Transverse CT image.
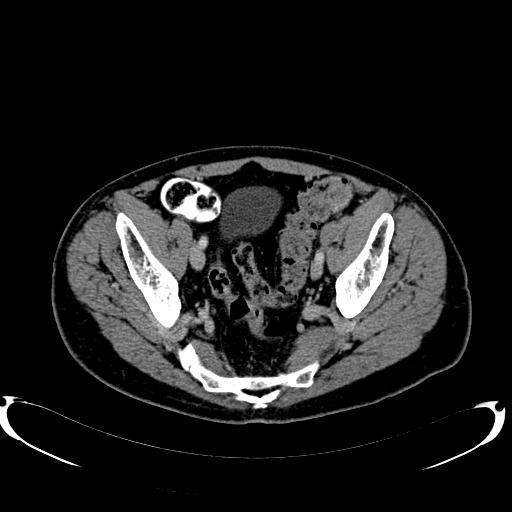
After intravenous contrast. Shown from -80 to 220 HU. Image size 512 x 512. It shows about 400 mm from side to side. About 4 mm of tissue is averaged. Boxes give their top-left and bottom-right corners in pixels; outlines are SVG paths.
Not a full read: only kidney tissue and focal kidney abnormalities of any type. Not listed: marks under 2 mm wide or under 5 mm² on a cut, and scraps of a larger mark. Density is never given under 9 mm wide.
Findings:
This slice is roughly 12 cm below the level of the kidneys and shows no kidney.